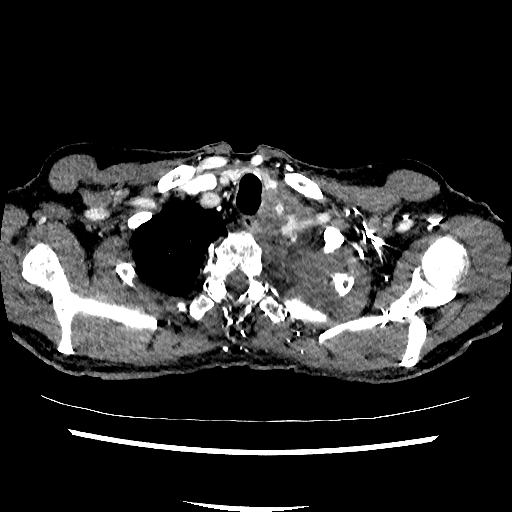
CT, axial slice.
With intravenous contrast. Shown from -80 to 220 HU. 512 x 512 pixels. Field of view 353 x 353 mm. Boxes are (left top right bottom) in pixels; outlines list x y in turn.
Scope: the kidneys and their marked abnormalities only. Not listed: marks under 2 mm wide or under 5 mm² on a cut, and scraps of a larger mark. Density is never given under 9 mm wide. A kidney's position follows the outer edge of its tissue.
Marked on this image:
This slice is about 22 cm above the level of the kidneys and shows no kidney.